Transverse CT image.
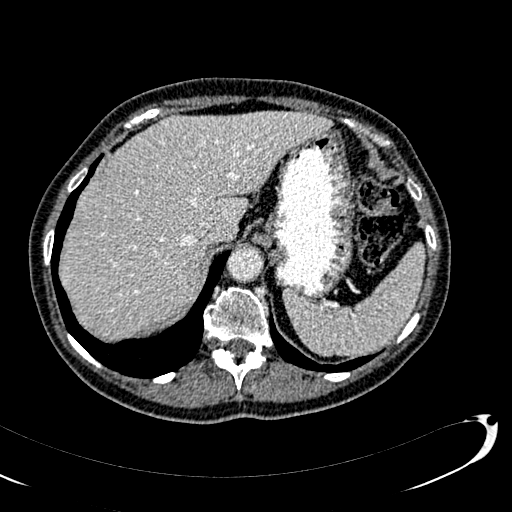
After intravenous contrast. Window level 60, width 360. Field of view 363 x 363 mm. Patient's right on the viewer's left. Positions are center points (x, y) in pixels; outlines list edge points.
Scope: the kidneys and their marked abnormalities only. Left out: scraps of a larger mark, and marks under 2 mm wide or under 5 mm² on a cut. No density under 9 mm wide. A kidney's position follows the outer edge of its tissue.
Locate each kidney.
No kidney is on this slice, which lies less than 3 cm above the level of the kidneys.
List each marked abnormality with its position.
None.